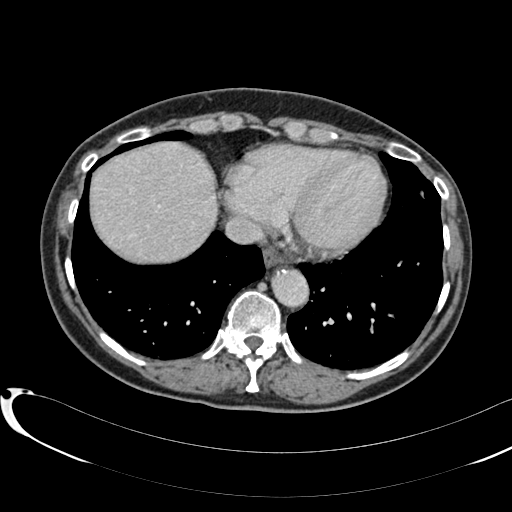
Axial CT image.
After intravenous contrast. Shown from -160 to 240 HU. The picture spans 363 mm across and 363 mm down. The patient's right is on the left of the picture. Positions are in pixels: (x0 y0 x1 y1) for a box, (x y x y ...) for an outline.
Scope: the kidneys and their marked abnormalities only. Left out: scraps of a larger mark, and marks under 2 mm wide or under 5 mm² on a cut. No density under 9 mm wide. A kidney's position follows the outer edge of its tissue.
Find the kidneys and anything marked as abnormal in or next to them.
This slice is about 6 cm above the level of the kidneys and shows no kidney.